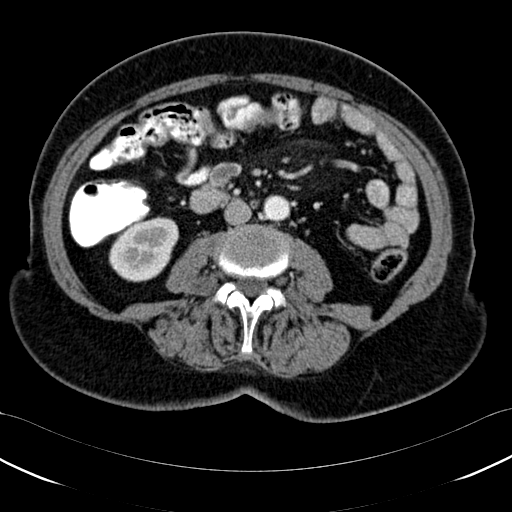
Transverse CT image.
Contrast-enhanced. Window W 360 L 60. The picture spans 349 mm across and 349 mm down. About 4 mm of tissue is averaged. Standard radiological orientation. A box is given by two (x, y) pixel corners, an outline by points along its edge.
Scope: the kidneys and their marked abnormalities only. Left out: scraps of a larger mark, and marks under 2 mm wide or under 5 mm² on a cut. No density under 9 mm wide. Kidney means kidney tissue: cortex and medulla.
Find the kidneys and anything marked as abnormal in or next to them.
Right kidney tissue: (108, 215)-(181, 284), cut through its lower third. No left kidney on this image.